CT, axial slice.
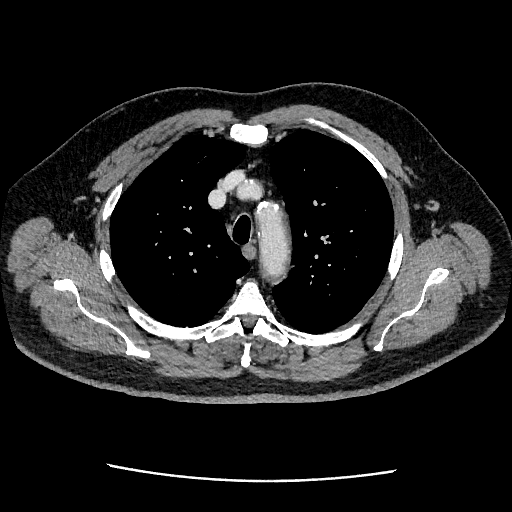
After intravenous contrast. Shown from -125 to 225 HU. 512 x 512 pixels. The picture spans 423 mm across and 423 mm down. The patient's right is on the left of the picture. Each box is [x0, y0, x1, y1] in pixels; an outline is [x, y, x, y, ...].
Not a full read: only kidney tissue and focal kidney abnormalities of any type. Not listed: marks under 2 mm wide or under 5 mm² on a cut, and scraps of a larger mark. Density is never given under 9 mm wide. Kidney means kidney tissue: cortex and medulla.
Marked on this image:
This slice is about 21 cm above the level of the kidneys and shows no kidney.